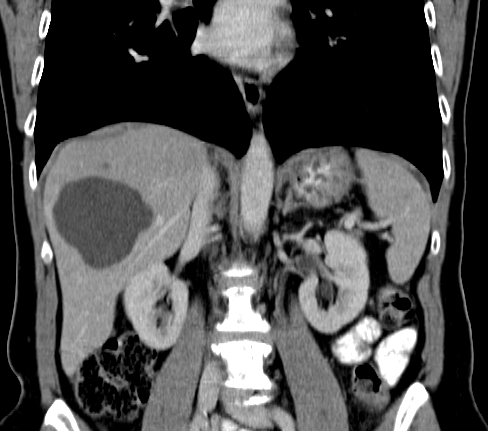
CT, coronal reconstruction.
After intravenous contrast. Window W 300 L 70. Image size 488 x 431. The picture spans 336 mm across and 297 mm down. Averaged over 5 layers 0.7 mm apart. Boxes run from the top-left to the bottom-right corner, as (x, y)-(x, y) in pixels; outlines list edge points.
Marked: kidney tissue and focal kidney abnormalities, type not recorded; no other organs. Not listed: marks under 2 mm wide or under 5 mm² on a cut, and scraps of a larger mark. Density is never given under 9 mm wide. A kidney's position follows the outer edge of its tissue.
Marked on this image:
Right kidney tissue: (122, 261)-(190, 352). Left kidney tissue: (298, 228)-(371, 335).
No focal abnormality is marked in either kidney on this image.